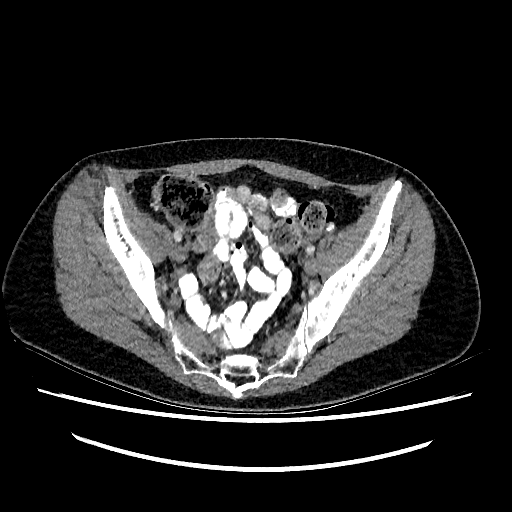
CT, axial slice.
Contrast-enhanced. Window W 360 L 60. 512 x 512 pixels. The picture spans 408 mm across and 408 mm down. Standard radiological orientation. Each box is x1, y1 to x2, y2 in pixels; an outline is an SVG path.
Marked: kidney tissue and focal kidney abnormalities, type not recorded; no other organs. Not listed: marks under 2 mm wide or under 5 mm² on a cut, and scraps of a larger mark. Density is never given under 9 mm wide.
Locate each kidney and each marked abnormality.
This slice is roughly 12 cm below the level of the kidneys and shows no kidney.